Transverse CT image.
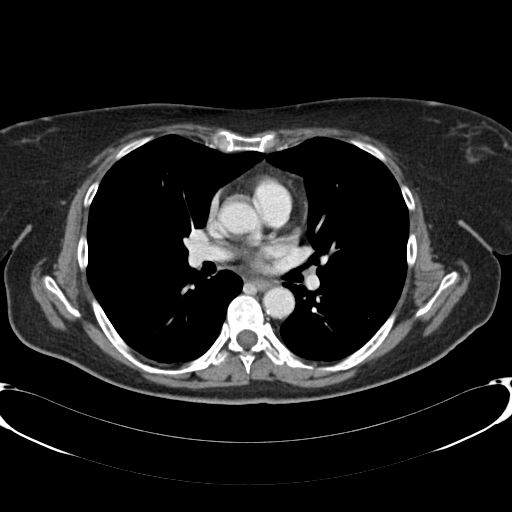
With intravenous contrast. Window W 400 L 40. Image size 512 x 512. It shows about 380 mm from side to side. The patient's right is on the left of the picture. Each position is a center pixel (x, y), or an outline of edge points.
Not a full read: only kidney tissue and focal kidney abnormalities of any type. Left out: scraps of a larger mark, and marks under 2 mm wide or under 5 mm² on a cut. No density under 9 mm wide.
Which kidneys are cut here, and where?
This slice is about 15 cm above the level of the kidney and shows no kidney.
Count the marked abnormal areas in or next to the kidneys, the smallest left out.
None.